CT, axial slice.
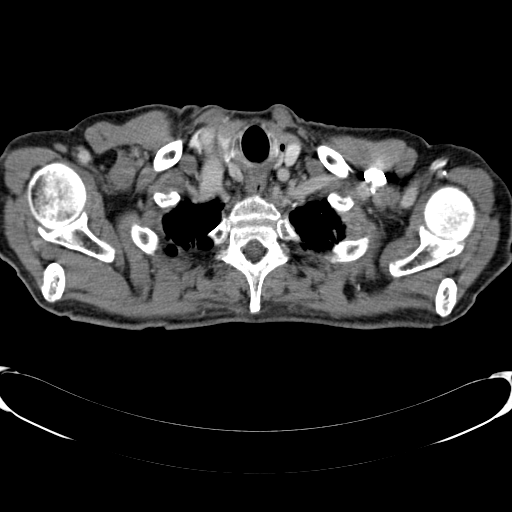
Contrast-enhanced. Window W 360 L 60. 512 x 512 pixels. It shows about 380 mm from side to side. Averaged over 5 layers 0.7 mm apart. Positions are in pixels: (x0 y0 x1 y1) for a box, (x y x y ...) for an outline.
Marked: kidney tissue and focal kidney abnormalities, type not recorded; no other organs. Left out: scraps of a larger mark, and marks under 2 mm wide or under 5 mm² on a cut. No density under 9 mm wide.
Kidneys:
This slice is about 26 cm above the level of the kidneys and shows no kidney.